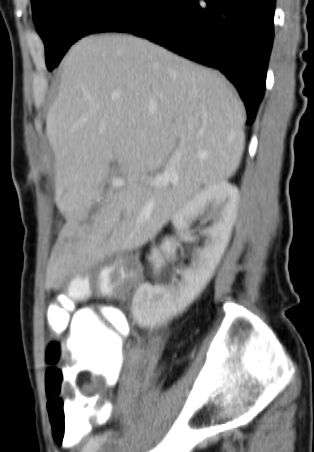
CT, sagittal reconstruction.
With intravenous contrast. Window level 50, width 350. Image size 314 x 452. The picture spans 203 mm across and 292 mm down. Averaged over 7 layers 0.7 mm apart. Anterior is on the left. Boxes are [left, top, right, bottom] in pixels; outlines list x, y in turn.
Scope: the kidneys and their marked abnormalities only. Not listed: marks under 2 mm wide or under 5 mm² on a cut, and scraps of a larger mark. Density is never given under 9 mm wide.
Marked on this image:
The right renal parenchyma is at [130, 178, 241, 330].
No focal abnormality is marked in the right kidney on this image.